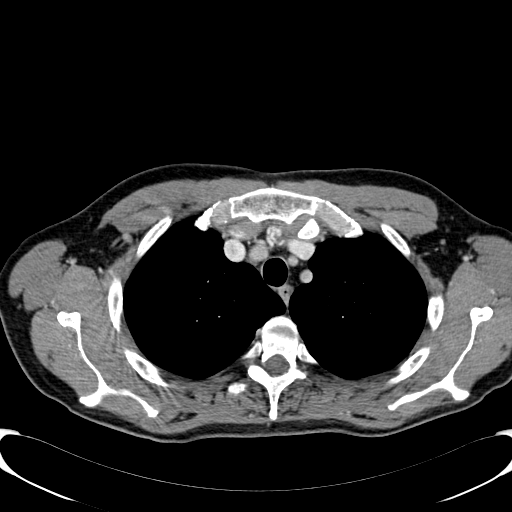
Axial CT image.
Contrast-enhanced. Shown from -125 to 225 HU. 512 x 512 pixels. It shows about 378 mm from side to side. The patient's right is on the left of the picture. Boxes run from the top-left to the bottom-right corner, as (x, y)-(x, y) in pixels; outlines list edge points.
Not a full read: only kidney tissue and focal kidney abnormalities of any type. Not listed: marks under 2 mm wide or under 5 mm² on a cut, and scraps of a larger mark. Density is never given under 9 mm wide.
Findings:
This slice is about 24 cm above the level of the kidney and shows no kidney.